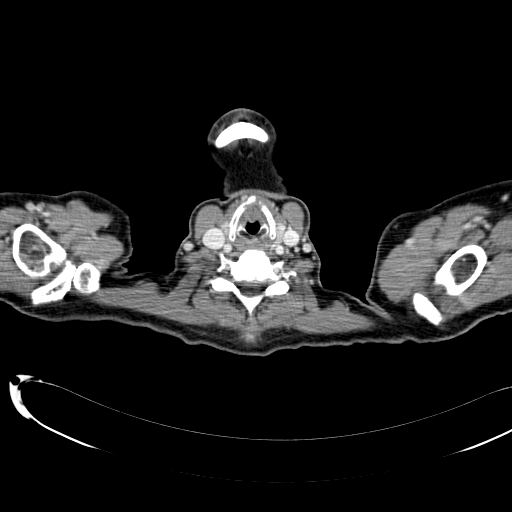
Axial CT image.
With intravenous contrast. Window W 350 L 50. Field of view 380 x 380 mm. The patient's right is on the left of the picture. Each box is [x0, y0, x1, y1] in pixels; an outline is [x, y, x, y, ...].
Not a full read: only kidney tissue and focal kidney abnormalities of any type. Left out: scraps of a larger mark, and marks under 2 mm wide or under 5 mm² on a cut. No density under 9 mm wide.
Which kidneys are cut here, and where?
This slice is about 27 cm above the level of the kidneys and shows no kidney.
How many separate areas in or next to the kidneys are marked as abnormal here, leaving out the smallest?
None.